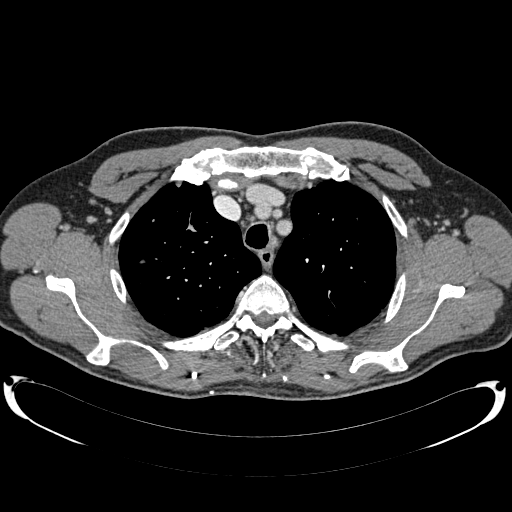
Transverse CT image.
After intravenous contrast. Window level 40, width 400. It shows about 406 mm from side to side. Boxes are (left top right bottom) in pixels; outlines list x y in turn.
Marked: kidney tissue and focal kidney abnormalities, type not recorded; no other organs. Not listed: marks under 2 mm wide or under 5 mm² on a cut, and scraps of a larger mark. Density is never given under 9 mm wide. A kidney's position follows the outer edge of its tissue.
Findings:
The slice lies above the level of the kidneys, by about 24 cm; no kidney tissue is cut.